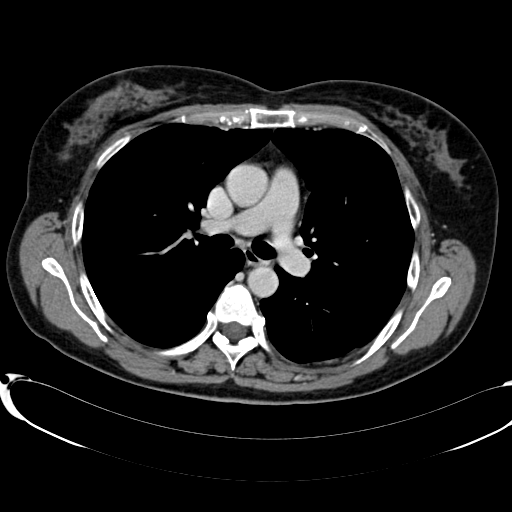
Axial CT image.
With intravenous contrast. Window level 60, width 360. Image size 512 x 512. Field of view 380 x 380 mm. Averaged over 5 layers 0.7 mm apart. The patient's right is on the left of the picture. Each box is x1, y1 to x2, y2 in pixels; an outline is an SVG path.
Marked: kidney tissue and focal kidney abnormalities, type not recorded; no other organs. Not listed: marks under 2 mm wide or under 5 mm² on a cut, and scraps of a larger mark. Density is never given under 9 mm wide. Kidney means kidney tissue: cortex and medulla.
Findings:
No kidney is on this slice, which lies about 18 cm above the level of the kidneys.